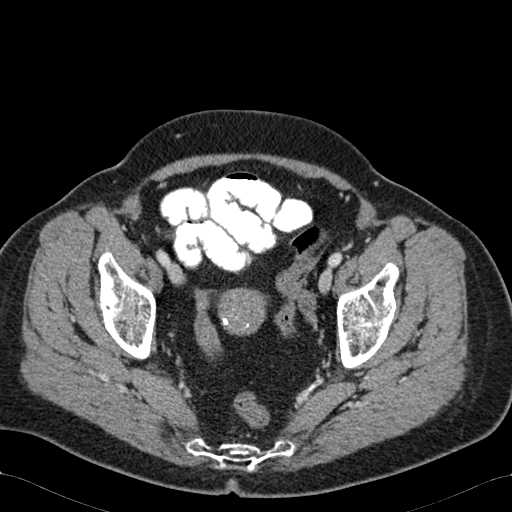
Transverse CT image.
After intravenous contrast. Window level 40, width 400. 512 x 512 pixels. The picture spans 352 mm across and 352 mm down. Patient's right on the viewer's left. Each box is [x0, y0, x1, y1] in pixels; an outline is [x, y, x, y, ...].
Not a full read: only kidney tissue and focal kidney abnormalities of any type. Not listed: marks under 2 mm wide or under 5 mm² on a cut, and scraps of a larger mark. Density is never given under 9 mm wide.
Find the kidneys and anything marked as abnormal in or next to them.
The slice lies below the level of the kidney, by about 12 cm; no kidney tissue is cut.